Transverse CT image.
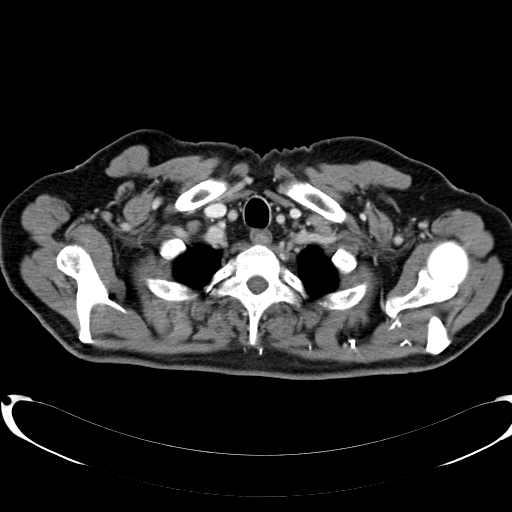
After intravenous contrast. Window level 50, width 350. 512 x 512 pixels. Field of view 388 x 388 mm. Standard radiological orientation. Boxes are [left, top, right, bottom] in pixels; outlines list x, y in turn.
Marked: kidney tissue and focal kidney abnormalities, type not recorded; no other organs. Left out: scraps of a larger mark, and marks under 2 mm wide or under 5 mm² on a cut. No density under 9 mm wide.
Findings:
The slice lies above the level of the kidneys, by roughly 28 cm; no kidney tissue is cut.